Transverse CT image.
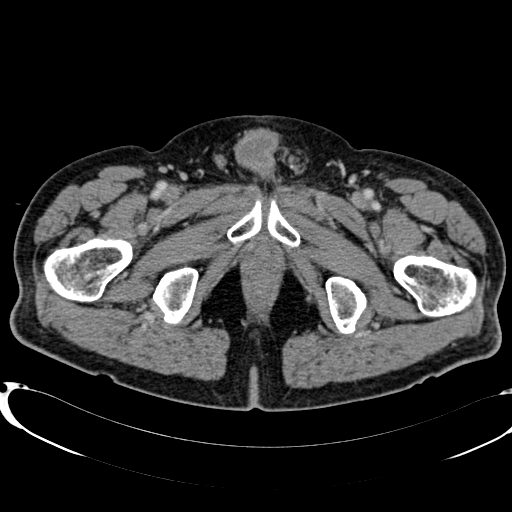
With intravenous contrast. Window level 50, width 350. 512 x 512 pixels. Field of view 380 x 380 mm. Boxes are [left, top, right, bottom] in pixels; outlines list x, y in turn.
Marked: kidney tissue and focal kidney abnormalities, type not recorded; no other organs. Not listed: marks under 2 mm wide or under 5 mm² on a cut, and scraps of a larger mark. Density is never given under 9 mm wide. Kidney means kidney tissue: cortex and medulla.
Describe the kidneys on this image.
This slice is roughly 18 cm below the level of the kidney and shows no kidney.